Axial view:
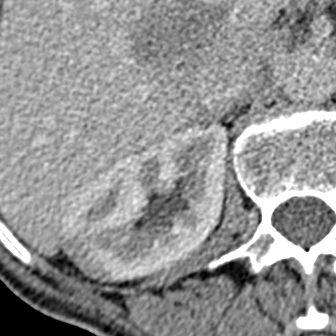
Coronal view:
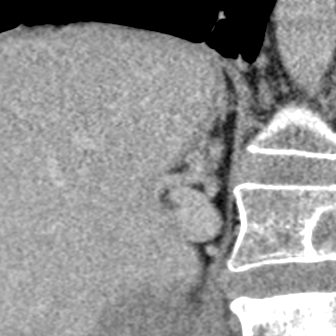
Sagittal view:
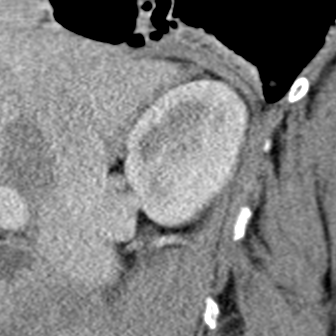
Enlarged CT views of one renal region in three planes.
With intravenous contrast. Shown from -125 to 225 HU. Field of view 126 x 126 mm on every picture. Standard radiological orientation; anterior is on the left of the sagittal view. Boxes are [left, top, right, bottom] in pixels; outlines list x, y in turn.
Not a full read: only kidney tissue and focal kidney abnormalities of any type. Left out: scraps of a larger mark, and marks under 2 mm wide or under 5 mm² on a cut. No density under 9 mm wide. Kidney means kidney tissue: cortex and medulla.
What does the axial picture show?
Right kidney tissue: outline [194, 125, 202, 125, 202, 129, 204, 131, 206, 131, 210, 125, 220, 125, 222, 129, 226, 131, 226, 135, 228, 137, 228, 144, 226, 146, 226, 162, 222, 164, 222, 167, 226, 169, 226, 188, 222, 190, 222, 208, 220, 210, 220, 218, 218, 223, 214, 226, 214, 230, 206, 236, 206, 240, 198, 248, 196, 253, 192, 254, 185, 262, 176, 264, 173, 269, 158, 272, 155, 276, 150, 278, 122, 280, 119, 284, 106, 284, 105, 280, 109, 276, 109, 272, 101, 263, 97, 253, 88, 248, 81, 238, 67, 239, 65, 237, 63, 233, 63, 219, 67, 213, 67, 209, 70, 208, 71, 203, 79, 197, 81, 189, 90, 184, 92, 180, 100, 176, 103, 171, 108, 170, 113, 163, 123, 160, 127, 155, 140, 154, 143, 149, 146, 149, 151, 145, 156, 145, 159, 141, 171, 137, 173, 133, 180, 133, 187, 127, 192, 127], at the level of its upper pole.
- Lesion of the right kidney, outline [70, 238, 82, 238, 89, 248, 97, 252, 101, 262, 109, 271, 109, 277, 104, 282, 96, 282, 92, 280, 81, 269, 80, 266, 74, 264, 65, 255, 63, 243]; only its edge is cut here.
- Lesion of the right kidney, at [200, 119, 212, 133]; smaller than 5 mm in this plane.
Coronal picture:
Right kidney [184, 140, 222, 182].
- Lesion of the right kidney, at [200, 147, 212, 157]; under 5 mm on this cut.
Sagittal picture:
The right renal parenchyma is at [122, 78, 249, 225].
- Right renal lesion, at [119, 147, 132, 157]; smaller than 5 mm in this plane.
Axial [200, 119, 212, 133], coronal [200, 147, 212, 157] and sagittal [119, 147, 132, 157] show the same lesion: right kidney, anteromedial upper pole, axial size under 5 mm.